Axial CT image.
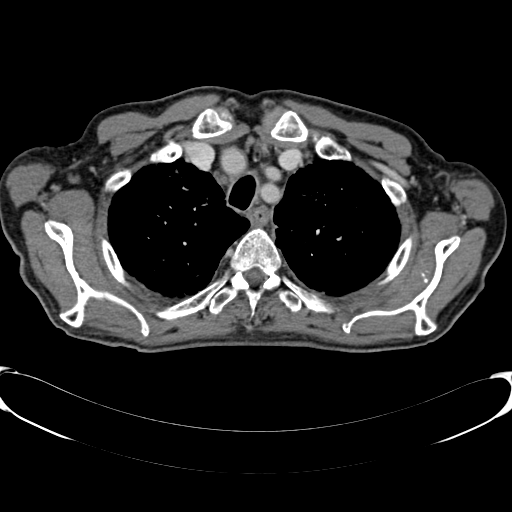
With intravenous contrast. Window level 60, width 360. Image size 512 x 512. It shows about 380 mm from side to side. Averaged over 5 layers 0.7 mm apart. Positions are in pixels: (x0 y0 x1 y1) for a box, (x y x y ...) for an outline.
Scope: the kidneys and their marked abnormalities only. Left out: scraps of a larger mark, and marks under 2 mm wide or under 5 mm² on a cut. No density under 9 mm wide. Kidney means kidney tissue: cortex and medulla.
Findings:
The slice lies above the level of the kidneys, by about 23 cm; no kidney tissue is cut.